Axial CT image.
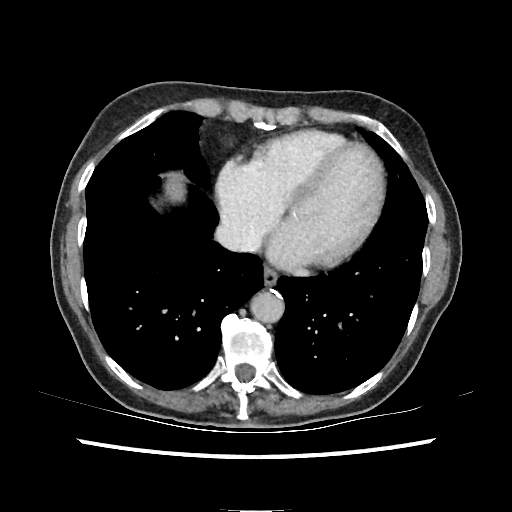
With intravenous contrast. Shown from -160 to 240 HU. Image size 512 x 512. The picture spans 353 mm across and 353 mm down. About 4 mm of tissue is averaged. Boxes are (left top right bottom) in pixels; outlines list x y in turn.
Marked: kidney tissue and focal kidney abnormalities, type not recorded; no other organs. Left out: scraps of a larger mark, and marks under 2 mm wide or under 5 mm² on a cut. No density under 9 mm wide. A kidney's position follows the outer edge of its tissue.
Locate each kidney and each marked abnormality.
No kidney is on this slice, which lies roughly 7 cm above the level of the kidneys.